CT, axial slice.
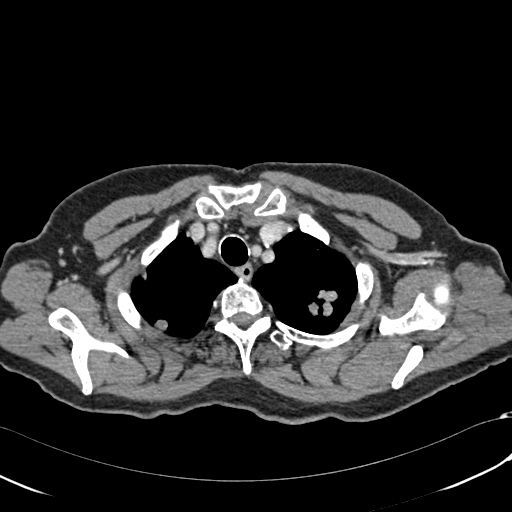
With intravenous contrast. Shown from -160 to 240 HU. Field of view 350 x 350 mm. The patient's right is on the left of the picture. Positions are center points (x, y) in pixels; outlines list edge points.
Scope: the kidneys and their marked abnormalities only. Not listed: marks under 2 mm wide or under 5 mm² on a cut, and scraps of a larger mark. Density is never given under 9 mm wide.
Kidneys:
The slice lies above the level of the kidneys, by about 24 cm; no kidney tissue is cut.